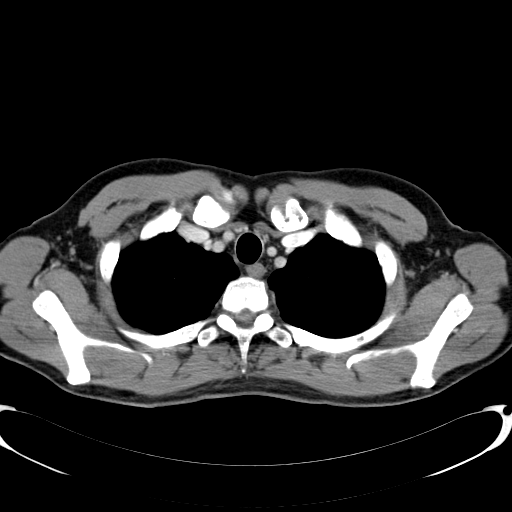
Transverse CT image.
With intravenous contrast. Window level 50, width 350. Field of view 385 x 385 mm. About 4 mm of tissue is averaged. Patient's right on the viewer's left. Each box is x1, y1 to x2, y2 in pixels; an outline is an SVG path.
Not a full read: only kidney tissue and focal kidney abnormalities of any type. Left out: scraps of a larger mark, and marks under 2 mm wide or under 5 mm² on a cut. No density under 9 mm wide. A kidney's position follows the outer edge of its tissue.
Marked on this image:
No kidney is on this slice, which lies about 28 cm above the level of the kidneys.